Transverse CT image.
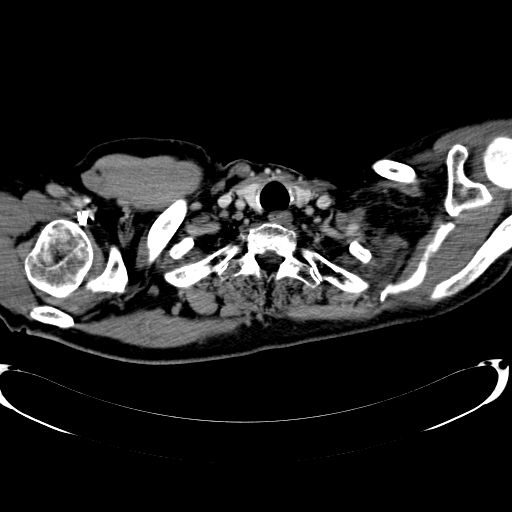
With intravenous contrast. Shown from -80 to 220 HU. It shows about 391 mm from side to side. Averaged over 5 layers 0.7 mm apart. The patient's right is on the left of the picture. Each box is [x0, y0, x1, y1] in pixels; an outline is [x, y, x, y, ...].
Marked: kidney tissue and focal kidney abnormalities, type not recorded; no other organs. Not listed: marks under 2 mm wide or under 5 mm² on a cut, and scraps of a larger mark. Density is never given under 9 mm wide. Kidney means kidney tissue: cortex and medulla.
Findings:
The slice lies above the level of the kidneys, by about 29 cm; no kidney tissue is cut.